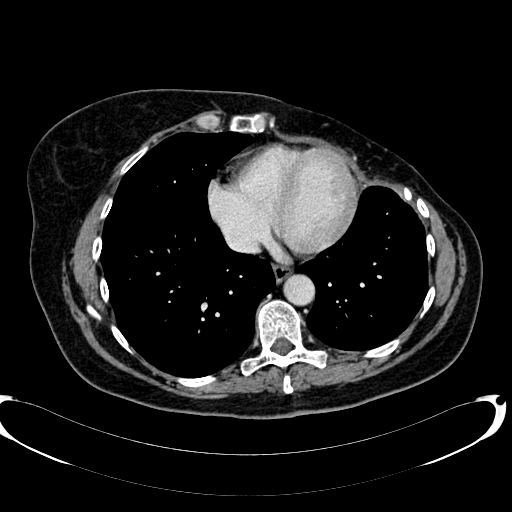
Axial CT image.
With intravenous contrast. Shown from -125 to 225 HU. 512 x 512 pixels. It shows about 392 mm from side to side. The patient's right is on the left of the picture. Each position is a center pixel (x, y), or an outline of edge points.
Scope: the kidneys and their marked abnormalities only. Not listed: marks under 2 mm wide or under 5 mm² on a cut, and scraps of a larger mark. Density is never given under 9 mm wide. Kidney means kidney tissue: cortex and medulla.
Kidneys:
The slice lies above the level of the kidneys, by about 8 cm; no kidney tissue is cut.